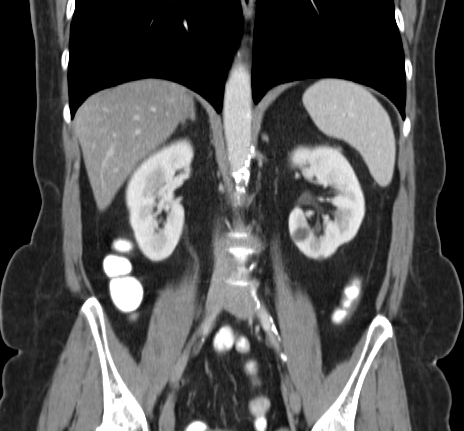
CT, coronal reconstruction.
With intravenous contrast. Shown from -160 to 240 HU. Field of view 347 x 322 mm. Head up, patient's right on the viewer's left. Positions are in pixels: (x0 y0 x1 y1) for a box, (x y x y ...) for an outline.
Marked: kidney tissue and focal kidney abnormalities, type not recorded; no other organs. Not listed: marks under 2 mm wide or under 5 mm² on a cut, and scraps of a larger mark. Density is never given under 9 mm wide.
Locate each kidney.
Right kidney (124 138 195 264). Left kidney tissue: outline (320 146 327 146 340 151 348 160 355 171 359 185 364 195 365 212 363 222 355 237 341 246 334 254 328 258 325 259 322 255 321 255 318 257 322 259 319 261 316 259 309 259 306 257 295 242 303 241 308 236 308 232 302 229 299 229 290 236 288 220 292 210 294 208 300 208 304 212 309 225 316 232 317 235 320 237 325 231 328 223 337 216 337 209 330 202 334 196 334 191 330 187 320 184 316 176 310 172 309 168 306 165 294 166 291 164 292 156 296 148).
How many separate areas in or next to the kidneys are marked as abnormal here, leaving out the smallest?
Two.
The left kidney has a focal abnormality of 14 x 9 mm, medial lower third, at (290 228 310 242); about 20 HU inside, close to water in density.
Left renal focal abnormality, at (317 254 325 260); smaller than 5 mm in this plane.
The right kidney shows no marked focal abnormality here.